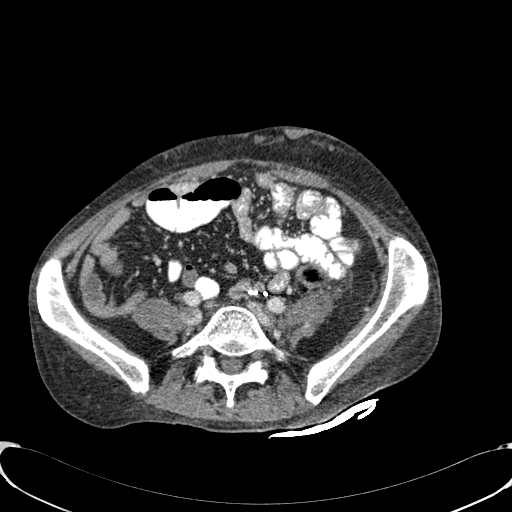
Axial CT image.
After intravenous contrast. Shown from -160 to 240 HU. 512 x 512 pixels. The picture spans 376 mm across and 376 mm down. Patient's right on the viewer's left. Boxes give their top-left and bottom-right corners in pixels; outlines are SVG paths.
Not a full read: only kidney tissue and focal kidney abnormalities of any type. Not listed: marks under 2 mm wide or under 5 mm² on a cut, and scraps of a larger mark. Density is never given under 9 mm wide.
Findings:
This slice is about 5 cm below the level of the kidneys and shows no kidney.